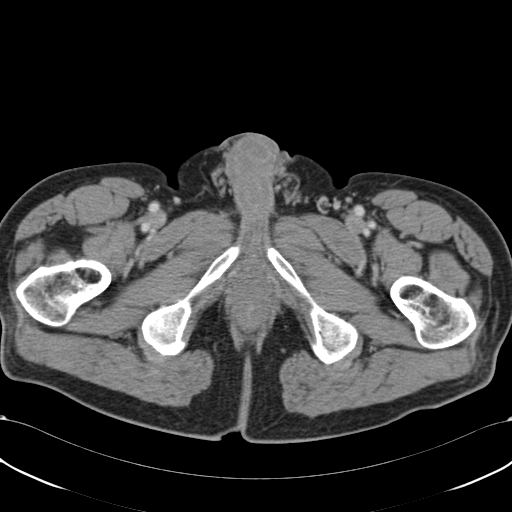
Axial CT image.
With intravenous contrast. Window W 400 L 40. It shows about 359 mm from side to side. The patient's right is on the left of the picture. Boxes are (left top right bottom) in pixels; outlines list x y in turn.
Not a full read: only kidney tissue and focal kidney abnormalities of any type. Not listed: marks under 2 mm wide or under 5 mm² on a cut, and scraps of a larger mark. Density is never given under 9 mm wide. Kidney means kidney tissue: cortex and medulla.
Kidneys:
This slice is roughly 20 cm below the level of the kidneys and shows no kidney.